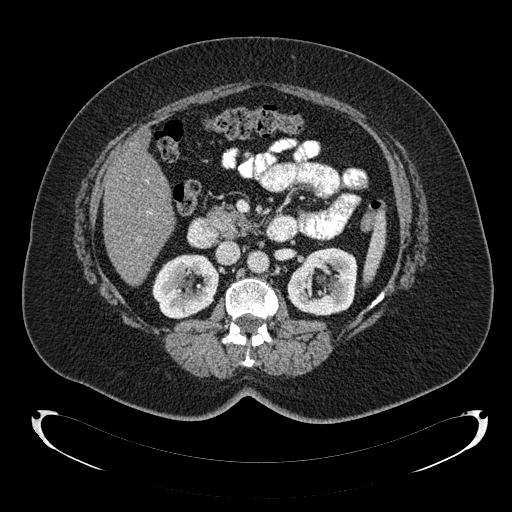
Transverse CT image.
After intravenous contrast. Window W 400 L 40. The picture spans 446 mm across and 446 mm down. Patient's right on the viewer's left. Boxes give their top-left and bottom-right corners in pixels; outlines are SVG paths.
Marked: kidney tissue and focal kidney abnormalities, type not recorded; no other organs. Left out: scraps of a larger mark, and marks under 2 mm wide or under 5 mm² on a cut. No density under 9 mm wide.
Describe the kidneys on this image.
Right kidney tissue: x1=152 y1=254 x2=220 y2=320. The left renal parenchyma is at x1=286 y1=246 x2=359 y2=318.
5 mm focal abnormality of the right kidney, posterior part, at x1=181 y1=307 x2=187 y2=315. Marked area at the sinus of the left kidney, at x1=316 y1=274 x2=328 y2=286; only its edge is cut here; possibly part of the collecting system rather than a lesion.